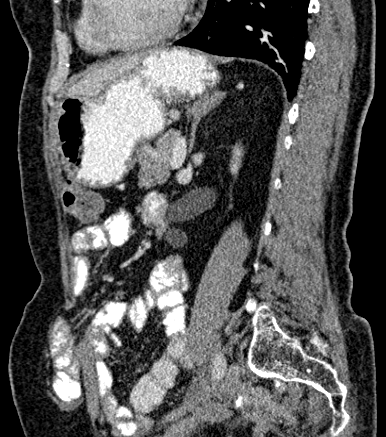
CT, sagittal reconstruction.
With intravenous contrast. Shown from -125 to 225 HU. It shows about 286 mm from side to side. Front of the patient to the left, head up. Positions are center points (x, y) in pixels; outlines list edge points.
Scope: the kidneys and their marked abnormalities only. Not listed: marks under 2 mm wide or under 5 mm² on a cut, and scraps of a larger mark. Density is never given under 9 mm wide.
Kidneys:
Left kidney tissue: outline (236, 146) (240, 147) (244, 152) (244, 159) (241, 162) (241, 169) (237, 173) (233, 174) (231, 173) (231, 151).
The left kidney shows no marked focal lesion here.